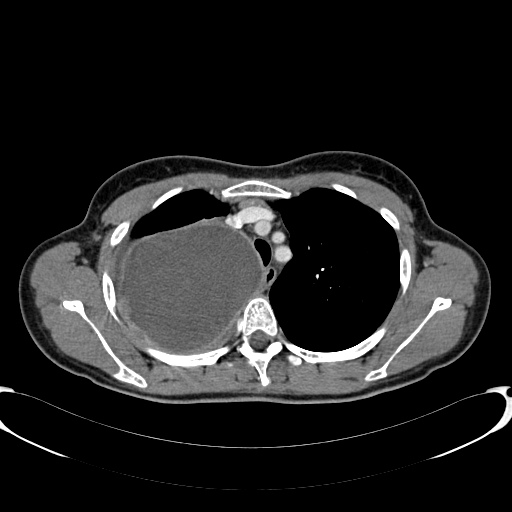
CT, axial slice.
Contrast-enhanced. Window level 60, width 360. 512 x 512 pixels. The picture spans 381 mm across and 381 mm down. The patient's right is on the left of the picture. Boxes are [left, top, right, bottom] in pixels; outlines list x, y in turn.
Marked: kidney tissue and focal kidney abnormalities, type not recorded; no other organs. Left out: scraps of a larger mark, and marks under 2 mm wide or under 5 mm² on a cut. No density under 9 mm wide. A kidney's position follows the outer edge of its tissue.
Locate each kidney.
No kidney is on this slice, which lies about 19 cm above the level of the kidneys.
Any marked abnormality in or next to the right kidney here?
No.
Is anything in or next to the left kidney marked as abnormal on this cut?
No.